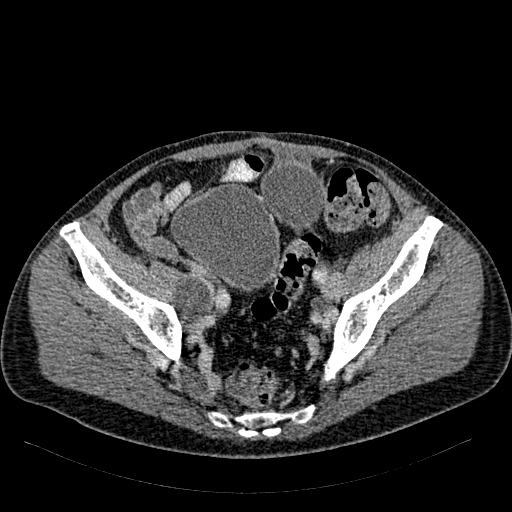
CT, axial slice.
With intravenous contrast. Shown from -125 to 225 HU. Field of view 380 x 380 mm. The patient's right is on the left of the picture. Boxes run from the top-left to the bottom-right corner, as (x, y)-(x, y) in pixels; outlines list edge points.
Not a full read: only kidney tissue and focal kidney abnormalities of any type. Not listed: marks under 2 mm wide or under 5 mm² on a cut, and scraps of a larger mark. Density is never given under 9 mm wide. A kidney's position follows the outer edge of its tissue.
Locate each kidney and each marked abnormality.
No kidney is on this slice, which lies about 10 cm below the level of the kidneys.